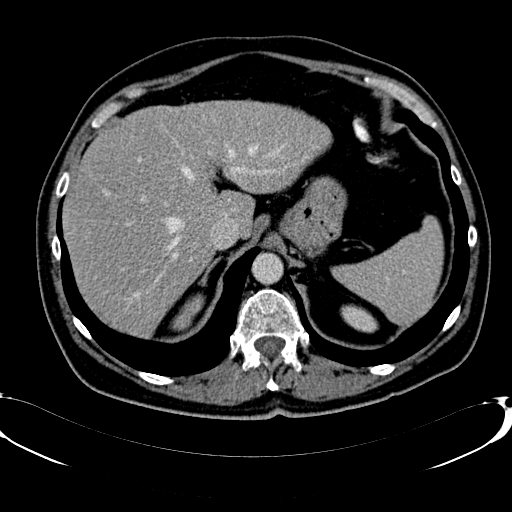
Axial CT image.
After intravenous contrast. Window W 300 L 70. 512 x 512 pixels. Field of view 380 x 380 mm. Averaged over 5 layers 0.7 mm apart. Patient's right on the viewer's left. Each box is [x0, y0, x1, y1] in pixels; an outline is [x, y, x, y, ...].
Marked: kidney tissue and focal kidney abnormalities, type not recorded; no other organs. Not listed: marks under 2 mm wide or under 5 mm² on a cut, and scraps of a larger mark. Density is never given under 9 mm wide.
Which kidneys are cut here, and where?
Right kidney tissue: outline [193, 295, 200, 295, 203, 299, 201, 311, 193, 322, 186, 329, 184, 330, 175, 329, 173, 323, 177, 317, 178, 313, 184, 306, 187, 300], cut through its upper pole. Left kidney tissue: outline [346, 306, 357, 307, 358, 309, 366, 311, 367, 313, 375, 319, 377, 323, 377, 329, 375, 331, 372, 331, 371, 333, 368, 333, 367, 331, 357, 330, 354, 329, 352, 326, 348, 325, 345, 322, 345, 320, 342, 318, 341, 314, 342, 307], at the level of its upper pole.
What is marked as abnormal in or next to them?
No focal abnormality is marked in either kidney on this image.